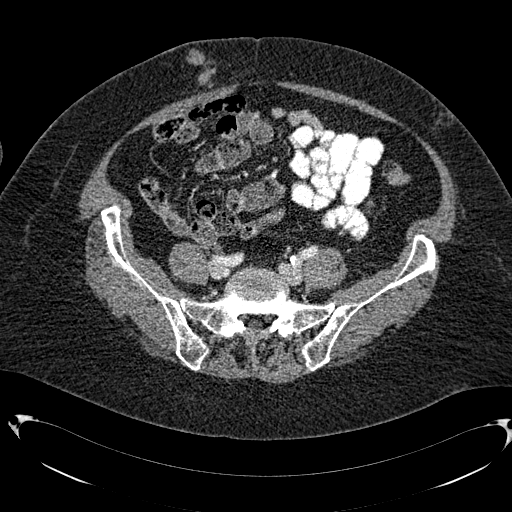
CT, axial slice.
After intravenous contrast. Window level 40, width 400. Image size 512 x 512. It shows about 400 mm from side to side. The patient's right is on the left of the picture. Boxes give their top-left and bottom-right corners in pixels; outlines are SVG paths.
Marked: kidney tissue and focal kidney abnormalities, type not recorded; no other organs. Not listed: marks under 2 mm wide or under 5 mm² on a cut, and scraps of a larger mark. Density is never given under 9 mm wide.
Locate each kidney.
No kidney is on this slice, which lies about 4 cm below the level of the kidneys.
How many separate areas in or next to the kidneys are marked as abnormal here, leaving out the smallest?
None.